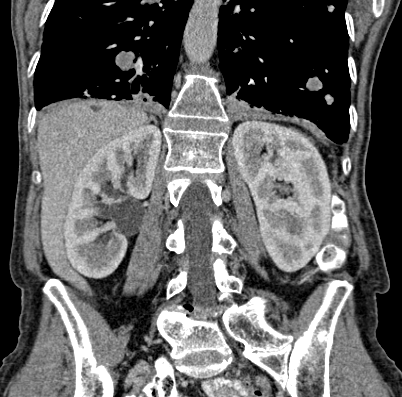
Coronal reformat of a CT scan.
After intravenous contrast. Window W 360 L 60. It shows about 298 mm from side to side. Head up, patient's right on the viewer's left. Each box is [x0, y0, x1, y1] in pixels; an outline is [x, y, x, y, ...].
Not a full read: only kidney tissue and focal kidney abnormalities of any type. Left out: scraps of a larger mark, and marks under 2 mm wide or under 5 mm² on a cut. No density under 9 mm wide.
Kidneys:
Right kidney tissue: outline [146, 125, 155, 126, 162, 134, 162, 144, 159, 159, 156, 165, 153, 184, 150, 193, 142, 197, 136, 197, 132, 195, 129, 191, 127, 181, 129, 176, 135, 171, 138, 163, 137, 158, 135, 157, 133, 159, 133, 162, 125, 169, 121, 178, 120, 193, 114, 193, 112, 194, 117, 198, 117, 202, 112, 205, 102, 206, 100, 210, 100, 215, 97, 217, 102, 222, 115, 222, 117, 229, 124, 233, 128, 242, 125, 255, 116, 270, 106, 278, 95, 279, 89, 276, 85, 276, 76, 270, 69, 260, 66, 252, 66, 222, 78, 176, 85, 165, 102, 147, 104, 147, 114, 139, 122, 137, 134, 129]. Left kidney tissue: outline [247, 121, 267, 122, 300, 134, 311, 143, 321, 154, 326, 166, 327, 174, 329, 176, 331, 187, 332, 223, 326, 233, 326, 236, 322, 242, 321, 247, 316, 252, 315, 256, 306, 266, 293, 273, 287, 273, 279, 269, 273, 263, 264, 247, 264, 243, 260, 233, 259, 214, 257, 211, 257, 207, 252, 198, 252, 195, 245, 181, 244, 176, 241, 173, 241, 170, 238, 165, 238, 160, 234, 153, 232, 144, 233, 133, 240, 124].
No focal abnormality is marked in the left kidney on this image.